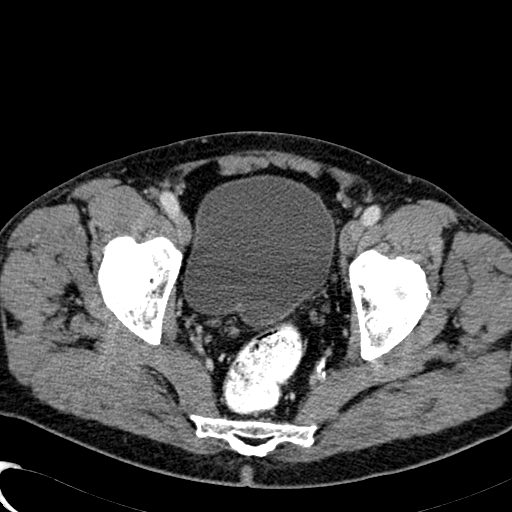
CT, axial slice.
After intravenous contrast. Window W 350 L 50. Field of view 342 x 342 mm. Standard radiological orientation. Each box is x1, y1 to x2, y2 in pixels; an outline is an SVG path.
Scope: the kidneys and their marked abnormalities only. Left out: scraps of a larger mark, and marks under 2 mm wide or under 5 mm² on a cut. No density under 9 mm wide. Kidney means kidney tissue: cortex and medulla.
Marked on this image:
The slice lies below the level of the kidneys, by roughly 12 cm; no kidney tissue is cut.